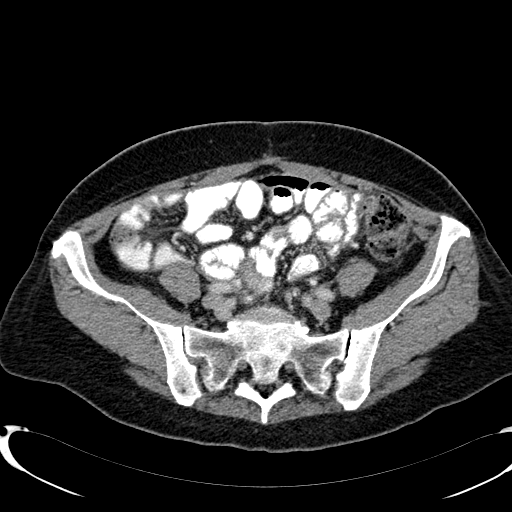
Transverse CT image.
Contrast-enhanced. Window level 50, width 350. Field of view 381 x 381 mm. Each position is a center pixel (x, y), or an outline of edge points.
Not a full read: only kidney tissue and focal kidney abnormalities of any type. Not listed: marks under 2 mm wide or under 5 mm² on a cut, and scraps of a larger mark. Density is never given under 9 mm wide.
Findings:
No kidney is on this slice, which lies roughly 6 cm below the level of the kidneys.